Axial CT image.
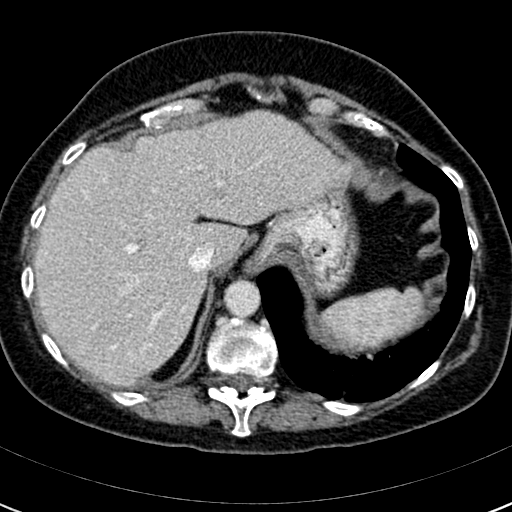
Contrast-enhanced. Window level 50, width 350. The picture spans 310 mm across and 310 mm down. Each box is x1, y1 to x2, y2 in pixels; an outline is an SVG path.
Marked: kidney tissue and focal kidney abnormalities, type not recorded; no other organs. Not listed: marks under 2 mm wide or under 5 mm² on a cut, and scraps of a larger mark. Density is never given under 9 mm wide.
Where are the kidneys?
This slice is about 3 cm above the level of the kidneys and shows no kidney.
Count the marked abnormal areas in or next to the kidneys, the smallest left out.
None.